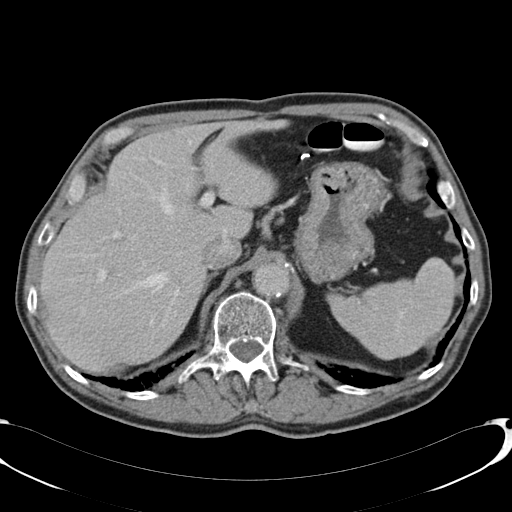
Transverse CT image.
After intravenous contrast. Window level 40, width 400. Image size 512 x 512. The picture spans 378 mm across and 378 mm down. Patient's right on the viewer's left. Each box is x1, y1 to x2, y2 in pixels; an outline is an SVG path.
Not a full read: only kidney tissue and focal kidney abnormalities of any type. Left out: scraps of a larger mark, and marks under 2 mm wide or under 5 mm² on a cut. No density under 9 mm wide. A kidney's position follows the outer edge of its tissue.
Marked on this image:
This slice is less than 3 cm above the level of the kidneys and shows no kidney.